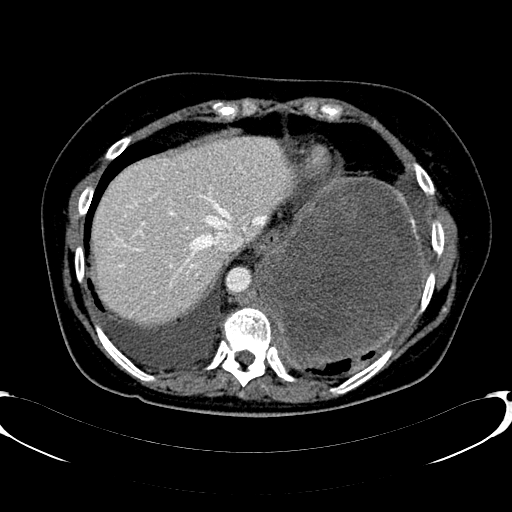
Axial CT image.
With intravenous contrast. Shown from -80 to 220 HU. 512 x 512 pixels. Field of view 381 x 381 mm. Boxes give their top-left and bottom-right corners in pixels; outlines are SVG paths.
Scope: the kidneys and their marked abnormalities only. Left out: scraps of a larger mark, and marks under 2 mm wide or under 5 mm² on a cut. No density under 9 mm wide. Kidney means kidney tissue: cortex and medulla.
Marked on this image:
This slice is about 3 cm above the level of the kidneys and shows no kidney.